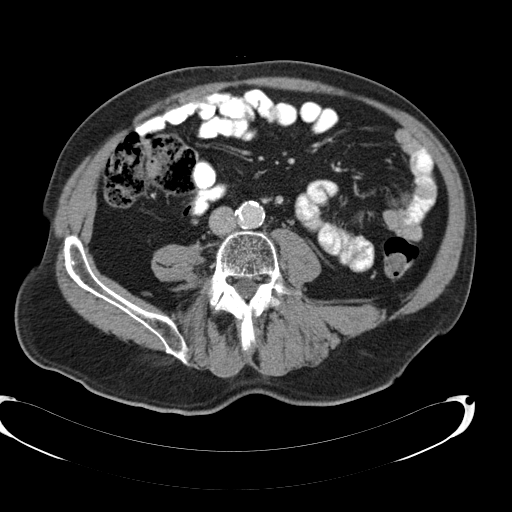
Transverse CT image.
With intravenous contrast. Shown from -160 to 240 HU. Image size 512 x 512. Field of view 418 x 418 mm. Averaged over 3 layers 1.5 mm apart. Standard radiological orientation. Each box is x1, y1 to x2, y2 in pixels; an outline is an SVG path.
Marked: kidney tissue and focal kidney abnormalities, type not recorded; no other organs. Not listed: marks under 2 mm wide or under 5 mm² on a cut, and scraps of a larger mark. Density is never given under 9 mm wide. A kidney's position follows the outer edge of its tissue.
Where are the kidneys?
No kidney is on this slice, which lies less than 3 cm below the level of the kidneys.
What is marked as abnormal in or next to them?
None.